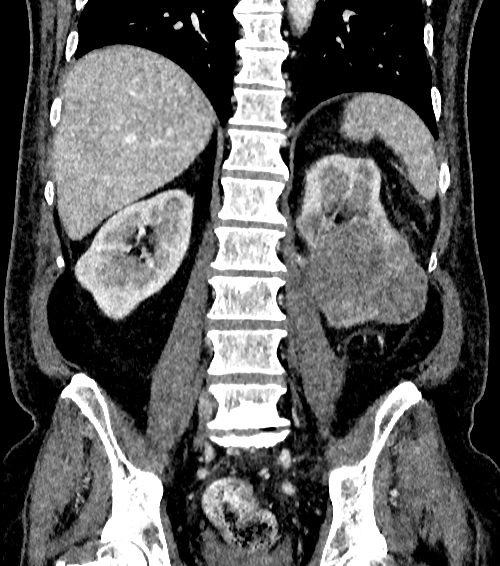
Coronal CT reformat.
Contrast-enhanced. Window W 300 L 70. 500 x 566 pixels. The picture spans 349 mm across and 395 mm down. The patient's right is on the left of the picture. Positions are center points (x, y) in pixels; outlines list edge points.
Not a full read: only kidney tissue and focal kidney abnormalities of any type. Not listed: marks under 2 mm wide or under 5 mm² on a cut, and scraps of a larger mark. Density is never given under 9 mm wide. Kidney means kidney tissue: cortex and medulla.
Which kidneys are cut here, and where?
Right kidney tissue: outline (176, 187) (181, 187) (185, 190) (186, 193) (192, 197) (192, 201) (194, 203) (194, 209) (192, 211) (191, 238) (189, 240) (185, 256) (175, 275) (157, 294) (149, 297) (127, 317) (118, 320) (114, 319) (102, 311) (95, 297) (88, 290) (85, 289) (77, 280) (77, 262) (92, 245) (96, 235) (102, 227) (120, 210) (131, 206) (135, 203) (145, 201) (163, 191) (168, 189) (174, 189). Left kidney tissue: outline (328, 155) (344, 155) (348, 157) (368, 158) (373, 159) (375, 161) (381, 173) (380, 200) (390, 223) (394, 227) (393, 229) (382, 229) (381, 226) (372, 224) (334, 225) (329, 227) (317, 227) (315, 229) (306, 229) (304, 230) (307, 231) (309, 233) (308, 235) (300, 235) (298, 233) (295, 215) (305, 198) (305, 174) (314, 163) (324, 156).
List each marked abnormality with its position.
- The left kidney has a focal lesion of 9.8 x 8.0 cm, outline (360, 223) (370, 223) (374, 225) (380, 225) (384, 229) (397, 230) (403, 234) (401, 237) (407, 241) (408, 245) (406, 246) (418, 256) (416, 260) (421, 263) (424, 269) (424, 276) (426, 282) (425, 304) (412, 321) (401, 323) (388, 323) (383, 321) (378, 321) (360, 324) (353, 327) (339, 328) (333, 326) (310, 305) (302, 287) (301, 276) (299, 272) (299, 267) (302, 264) (300, 254) (308, 250) (304, 247) (305, 243) (301, 235) (307, 235) (309, 233) (304, 230) (314, 229) (316, 227) (328, 227) (333, 225) (356, 225); about 65 HU inside, similar to the adjacent parenchyma (75 HU).
No focal lesion is recorded in the right kidney on this cut.